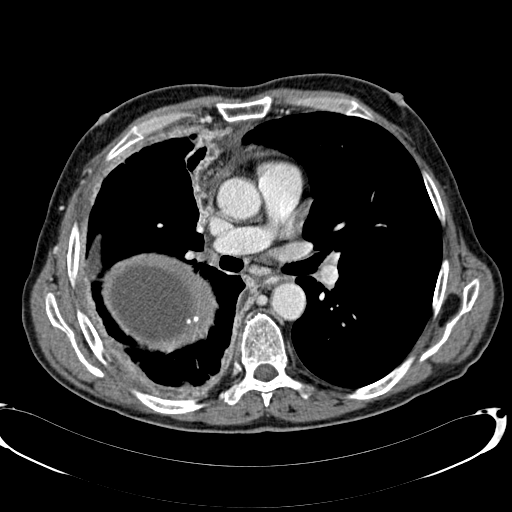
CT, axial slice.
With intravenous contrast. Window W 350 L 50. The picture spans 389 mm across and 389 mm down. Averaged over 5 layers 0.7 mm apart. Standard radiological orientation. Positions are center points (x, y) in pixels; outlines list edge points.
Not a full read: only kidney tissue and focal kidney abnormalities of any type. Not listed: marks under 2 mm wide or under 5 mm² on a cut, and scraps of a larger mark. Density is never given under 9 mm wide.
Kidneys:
The slice lies above the level of the kidney, by roughly 15 cm; no kidney tissue is cut.